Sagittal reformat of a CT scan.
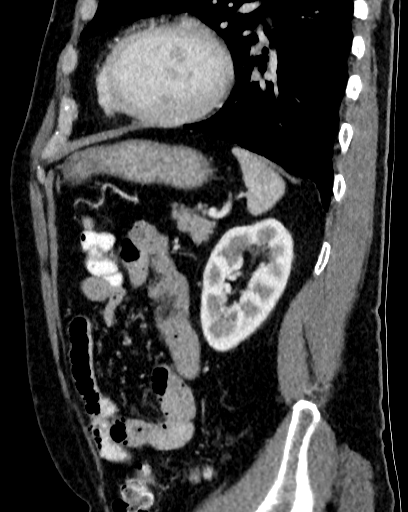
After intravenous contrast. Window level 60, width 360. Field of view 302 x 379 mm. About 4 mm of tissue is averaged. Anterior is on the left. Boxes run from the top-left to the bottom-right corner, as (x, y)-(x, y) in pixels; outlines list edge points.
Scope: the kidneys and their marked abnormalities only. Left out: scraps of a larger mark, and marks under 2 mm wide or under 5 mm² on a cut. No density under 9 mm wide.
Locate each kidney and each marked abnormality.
Left kidney tissue: (198, 216)-(295, 353).